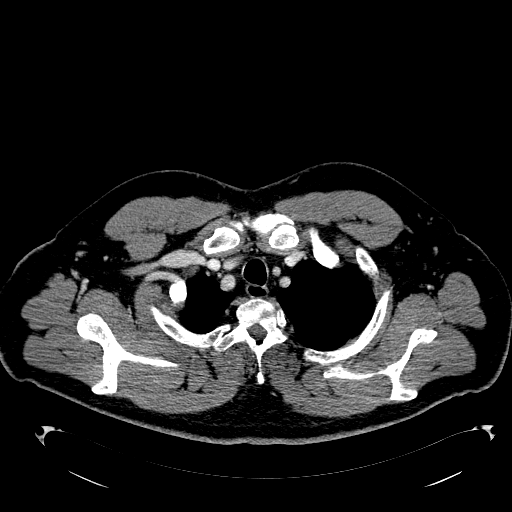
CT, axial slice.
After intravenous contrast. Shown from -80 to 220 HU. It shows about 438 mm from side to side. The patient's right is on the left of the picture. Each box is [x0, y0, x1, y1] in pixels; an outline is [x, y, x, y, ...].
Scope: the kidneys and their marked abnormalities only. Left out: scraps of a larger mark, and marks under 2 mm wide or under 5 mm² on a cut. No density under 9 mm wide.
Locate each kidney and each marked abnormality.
The slice lies above the level of the kidneys, by about 26 cm; no kidney tissue is cut.